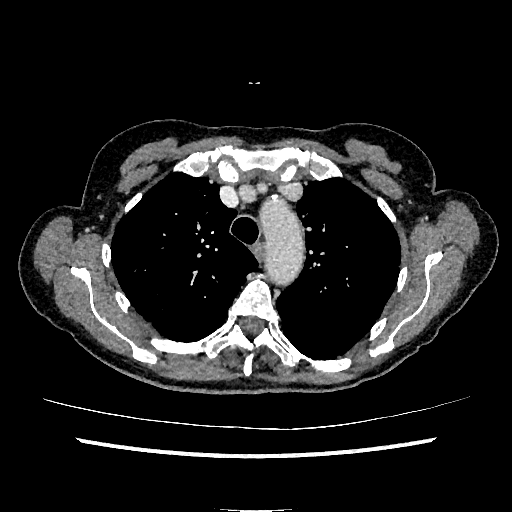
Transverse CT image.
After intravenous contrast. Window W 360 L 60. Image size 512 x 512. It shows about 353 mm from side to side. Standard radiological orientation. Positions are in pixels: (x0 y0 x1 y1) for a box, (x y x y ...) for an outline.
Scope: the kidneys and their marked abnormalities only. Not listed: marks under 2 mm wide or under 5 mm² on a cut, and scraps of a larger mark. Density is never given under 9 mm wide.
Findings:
This slice is about 20 cm above the level of the kidneys and shows no kidney.